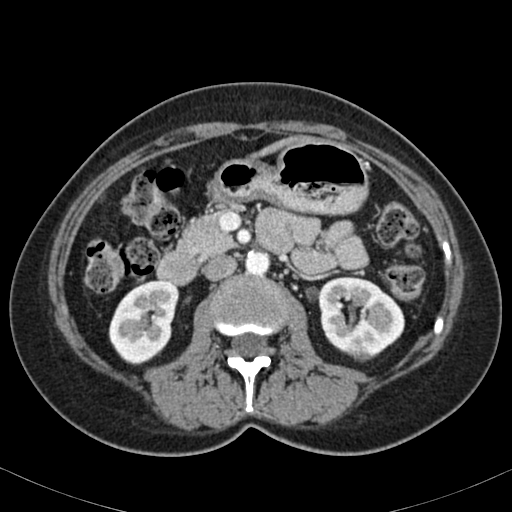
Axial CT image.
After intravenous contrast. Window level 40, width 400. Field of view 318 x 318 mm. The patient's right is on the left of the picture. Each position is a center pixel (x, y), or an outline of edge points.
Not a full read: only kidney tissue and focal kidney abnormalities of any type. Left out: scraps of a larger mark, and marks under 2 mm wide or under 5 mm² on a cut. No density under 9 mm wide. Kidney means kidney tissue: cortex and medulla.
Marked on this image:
Right kidney tissue: outline (151, 281) (166, 281) (174, 285) (178, 290) (178, 299) (175, 305) (175, 315) (170, 323) (170, 337) (164, 347) (151, 358) (141, 363) (131, 363) (121, 358) (118, 354) (112, 341) (110, 340) (109, 327) (116, 308) (121, 300) (134, 289). Left kidney tissue: outline (341, 277) (359, 278) (374, 283) (385, 292) (400, 307) (401, 311) (403, 312) (403, 332) (395, 341) (386, 346) (384, 349) (375, 355) (369, 356) (364, 347) (361, 345) (354, 346) (349, 353) (340, 350) (335, 347) (327, 337) (323, 322) (321, 326) (321, 314) (323, 316) (323, 315) (322, 309) (320, 306) (321, 290) (324, 285) (329, 281).
The left kidney has a lesion of 14 x 10 mm, posterior part, at center (360, 353); mean about 75 HU, lower than the kidney tissue beside it (about 170 HU).
No focal abnormality is marked in the right kidney on this image.